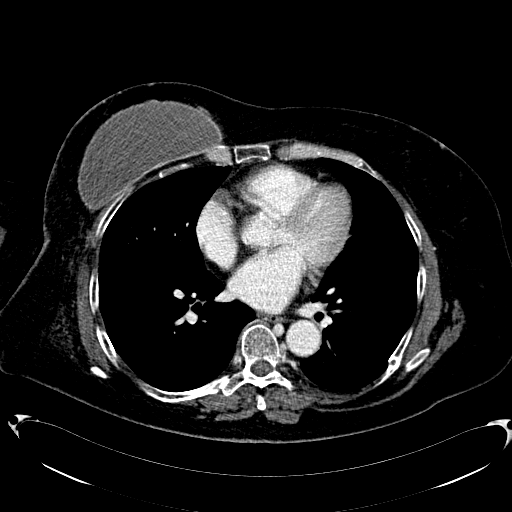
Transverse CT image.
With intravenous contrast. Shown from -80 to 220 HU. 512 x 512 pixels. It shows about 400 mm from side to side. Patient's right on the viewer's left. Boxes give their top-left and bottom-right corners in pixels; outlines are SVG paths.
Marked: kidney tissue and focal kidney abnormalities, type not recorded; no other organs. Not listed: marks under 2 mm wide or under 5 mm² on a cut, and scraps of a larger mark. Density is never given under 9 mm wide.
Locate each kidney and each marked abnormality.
This slice is roughly 12 cm above the level of the kidneys and shows no kidney.